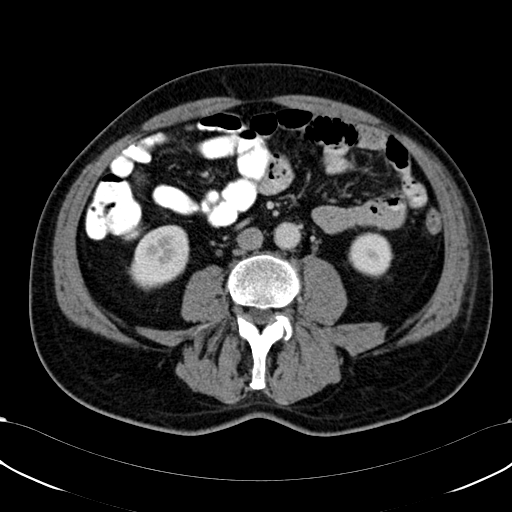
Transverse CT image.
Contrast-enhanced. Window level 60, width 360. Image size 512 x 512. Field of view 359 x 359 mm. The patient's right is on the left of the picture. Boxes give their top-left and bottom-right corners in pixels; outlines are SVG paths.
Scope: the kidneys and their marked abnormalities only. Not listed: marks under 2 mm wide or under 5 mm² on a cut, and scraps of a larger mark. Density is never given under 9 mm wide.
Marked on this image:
Right kidney tissue: x1=129 y1=223 x2=192 y2=290, cut through its lower third. Left kidney x1=347 y1=230 x2=394 y2=279, cut through its lower third.
The left kidney shows no marked abnormality here.